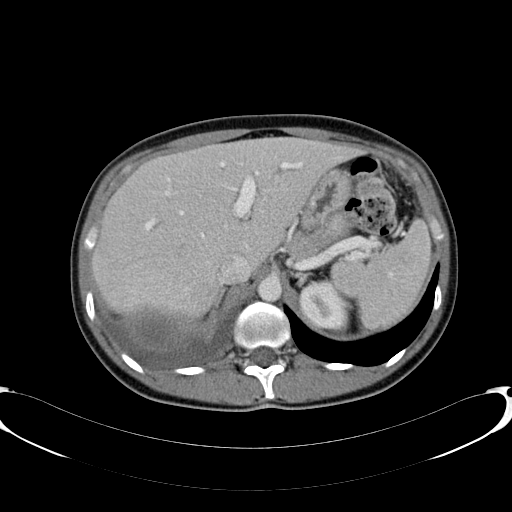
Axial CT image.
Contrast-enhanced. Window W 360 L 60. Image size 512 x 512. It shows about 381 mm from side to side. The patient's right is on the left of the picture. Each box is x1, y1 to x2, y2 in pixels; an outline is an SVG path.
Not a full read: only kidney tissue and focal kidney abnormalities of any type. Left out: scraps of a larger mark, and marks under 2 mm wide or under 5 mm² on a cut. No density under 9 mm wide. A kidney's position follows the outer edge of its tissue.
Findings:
No right kidney on this image. Left kidney tissue: x1=299 y1=281 x2=349 y2=332.